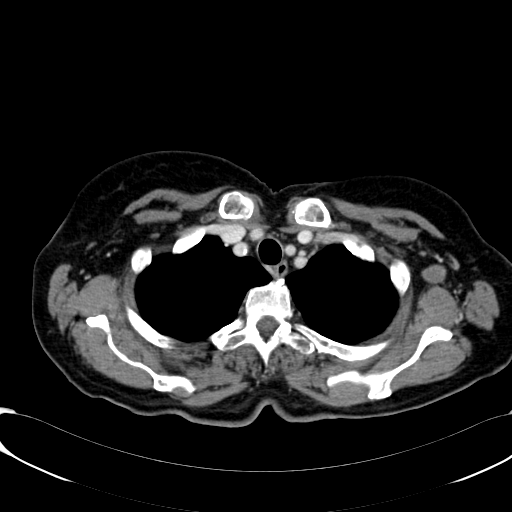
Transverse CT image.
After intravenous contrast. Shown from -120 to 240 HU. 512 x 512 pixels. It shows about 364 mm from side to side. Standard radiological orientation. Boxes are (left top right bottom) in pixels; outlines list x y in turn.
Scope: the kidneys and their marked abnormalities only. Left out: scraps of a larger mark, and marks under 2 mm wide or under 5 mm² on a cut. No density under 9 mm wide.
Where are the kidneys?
This slice is roughly 25 cm above the level of the kidneys and shows no kidney.
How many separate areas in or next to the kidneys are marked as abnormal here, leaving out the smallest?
None.